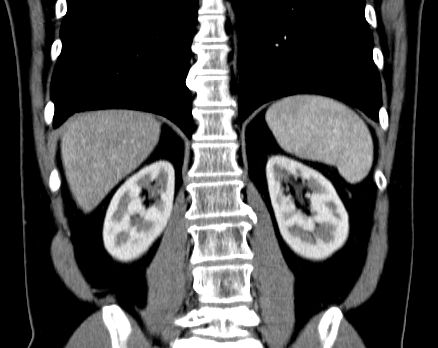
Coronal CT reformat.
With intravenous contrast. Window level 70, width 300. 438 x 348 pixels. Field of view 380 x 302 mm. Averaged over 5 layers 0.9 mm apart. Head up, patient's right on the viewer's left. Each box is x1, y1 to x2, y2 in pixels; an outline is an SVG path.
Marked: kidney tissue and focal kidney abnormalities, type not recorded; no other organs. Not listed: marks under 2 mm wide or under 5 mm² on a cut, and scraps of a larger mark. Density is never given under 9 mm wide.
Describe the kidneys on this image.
Right kidney tissue: x1=101 y1=159 x2=177 y2=264. Left kidney x1=263 y1=153 x2=351 y2=262.
No focal lesion is recorded in either kidney on this cut.